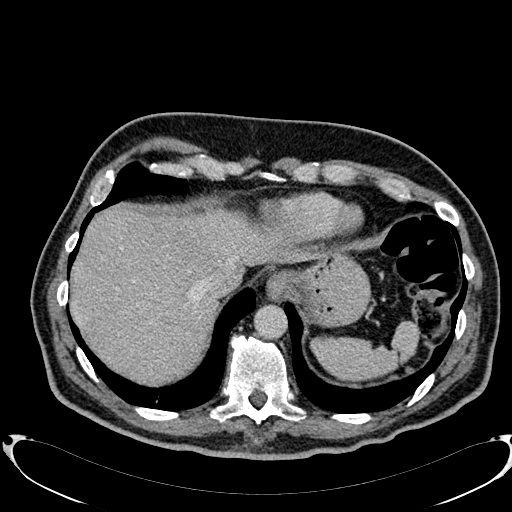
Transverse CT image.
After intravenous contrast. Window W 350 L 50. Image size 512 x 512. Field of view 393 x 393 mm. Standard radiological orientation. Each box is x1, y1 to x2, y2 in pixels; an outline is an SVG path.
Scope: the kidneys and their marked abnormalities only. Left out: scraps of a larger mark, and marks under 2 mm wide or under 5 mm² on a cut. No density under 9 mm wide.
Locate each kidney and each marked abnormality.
This slice is about 6 cm above the level of the kidneys and shows no kidney.